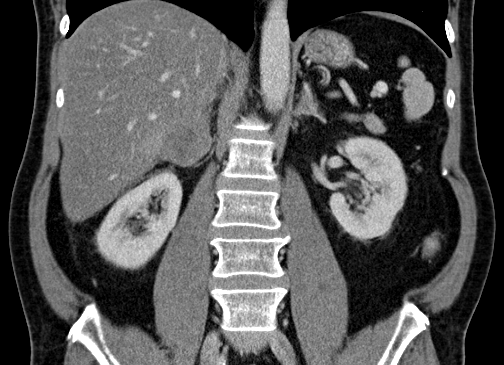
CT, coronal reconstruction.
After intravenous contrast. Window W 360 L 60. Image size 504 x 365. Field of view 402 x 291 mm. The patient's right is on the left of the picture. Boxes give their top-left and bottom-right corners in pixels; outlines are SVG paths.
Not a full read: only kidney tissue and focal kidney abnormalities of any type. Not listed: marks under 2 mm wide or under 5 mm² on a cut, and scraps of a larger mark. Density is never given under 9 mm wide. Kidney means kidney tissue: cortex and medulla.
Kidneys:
The right renal parenchyma is at x1=96 y1=169 x2=184 y2=270. Left kidney tissue: x1=328 y1=135 x2=408 y2=241.
No focal abnormality is marked in either kidney on this image.